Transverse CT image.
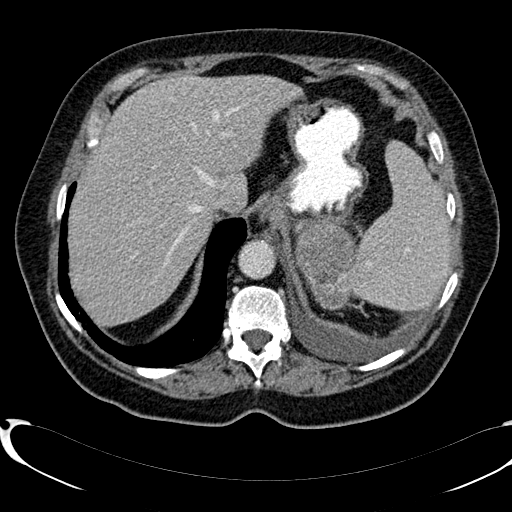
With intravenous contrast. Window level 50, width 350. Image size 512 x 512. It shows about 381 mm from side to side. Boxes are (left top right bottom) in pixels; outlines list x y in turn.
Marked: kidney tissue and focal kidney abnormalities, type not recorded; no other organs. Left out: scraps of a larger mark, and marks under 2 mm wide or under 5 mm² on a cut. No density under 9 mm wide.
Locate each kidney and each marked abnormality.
No right kidney on this image. No left kidney tissue is outlined on this cut, only the mass.
Mass next to the left kidney, 63 by 43 mm, outline (319 225 329 225 342 228 350 234 352 239 353 250 349 269 351 296 347 303 336 308 328 308 317 300 313 289 301 269 299 263 299 243 302 234 307 228); more likely adrenal than renal; attenuation near 55 HU.